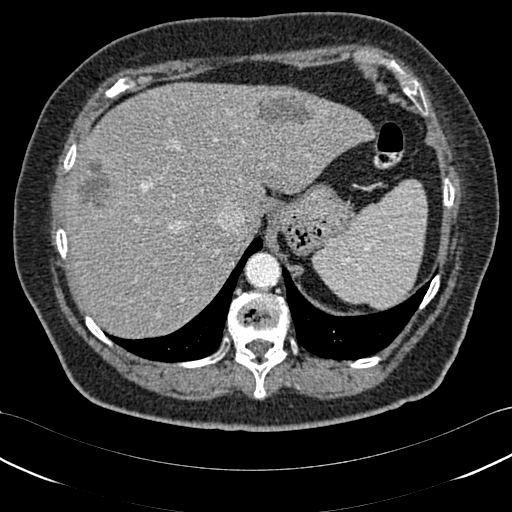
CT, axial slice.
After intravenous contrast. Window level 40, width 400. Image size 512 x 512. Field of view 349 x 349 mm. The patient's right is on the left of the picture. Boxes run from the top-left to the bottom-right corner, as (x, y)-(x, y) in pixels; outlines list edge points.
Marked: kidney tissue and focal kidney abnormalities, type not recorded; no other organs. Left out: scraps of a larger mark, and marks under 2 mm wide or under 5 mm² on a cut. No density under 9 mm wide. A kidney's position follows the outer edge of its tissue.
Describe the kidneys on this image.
This slice is less than 3 cm above the level of the kidneys and shows no kidney.